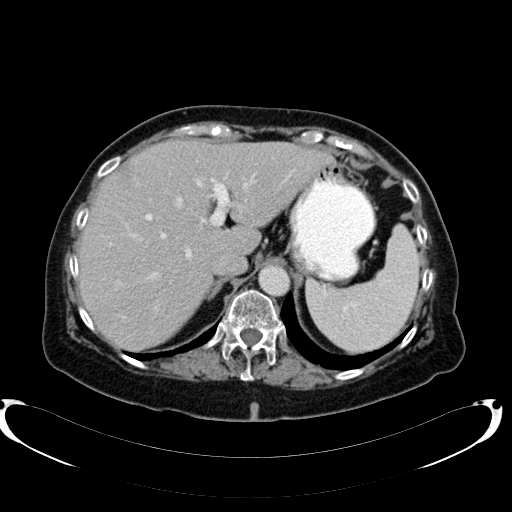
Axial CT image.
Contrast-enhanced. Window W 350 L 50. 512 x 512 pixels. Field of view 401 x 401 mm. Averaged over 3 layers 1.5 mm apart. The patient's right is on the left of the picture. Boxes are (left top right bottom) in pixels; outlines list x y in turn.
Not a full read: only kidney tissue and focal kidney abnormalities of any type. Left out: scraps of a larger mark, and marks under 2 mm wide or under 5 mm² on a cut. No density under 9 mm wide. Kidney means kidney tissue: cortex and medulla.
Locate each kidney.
No kidney is on this slice, which lies less than 3 cm above the level of the kidneys.
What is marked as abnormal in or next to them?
None.